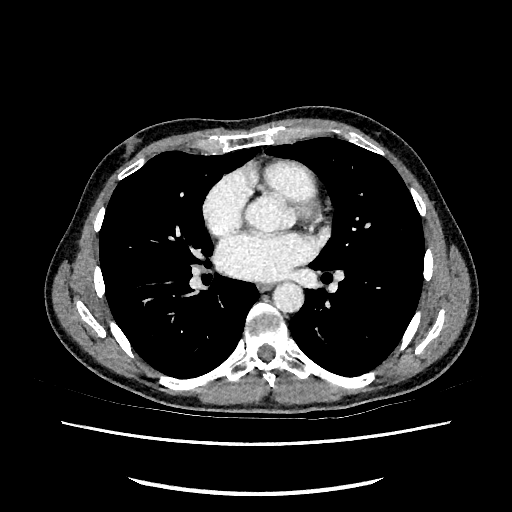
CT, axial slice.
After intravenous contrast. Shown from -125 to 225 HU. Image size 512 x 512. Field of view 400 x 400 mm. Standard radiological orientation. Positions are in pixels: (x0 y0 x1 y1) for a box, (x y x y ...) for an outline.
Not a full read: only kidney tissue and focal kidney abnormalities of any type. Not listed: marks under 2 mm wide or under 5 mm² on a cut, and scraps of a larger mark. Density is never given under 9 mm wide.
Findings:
The slice lies above the level of the kidneys, by about 13 cm; no kidney tissue is cut.